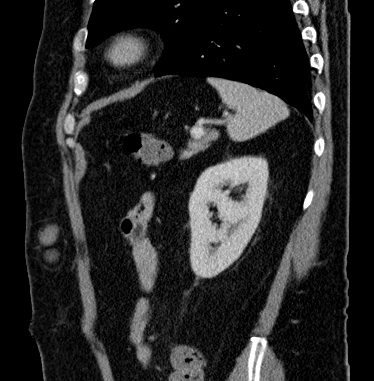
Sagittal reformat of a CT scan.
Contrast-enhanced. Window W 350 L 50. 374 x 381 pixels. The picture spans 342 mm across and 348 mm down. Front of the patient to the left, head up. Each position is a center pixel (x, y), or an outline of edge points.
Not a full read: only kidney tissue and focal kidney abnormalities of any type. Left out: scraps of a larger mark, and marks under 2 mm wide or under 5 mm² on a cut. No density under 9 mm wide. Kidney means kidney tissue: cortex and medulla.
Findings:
Left kidney tissue: outline (252, 156) (264, 158) (269, 168) (269, 179) (265, 200) (263, 204) (261, 221) (249, 244) (244, 250) (244, 252) (238, 257) (238, 259) (215, 277) (202, 279) (194, 274) (190, 265) (189, 198) (194, 190) (194, 185) (199, 175) (212, 166) (234, 158).
No focal abnormality is marked in the left kidney on this image.